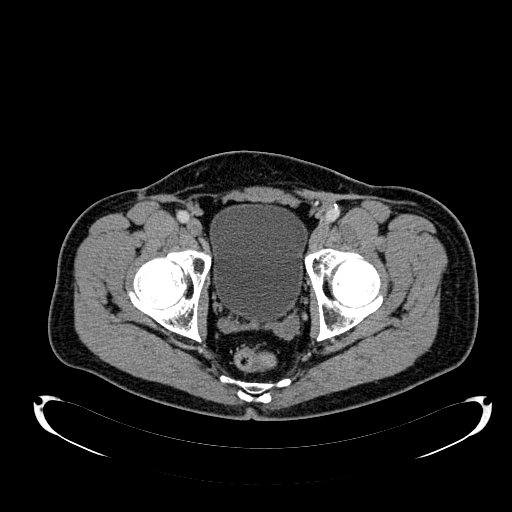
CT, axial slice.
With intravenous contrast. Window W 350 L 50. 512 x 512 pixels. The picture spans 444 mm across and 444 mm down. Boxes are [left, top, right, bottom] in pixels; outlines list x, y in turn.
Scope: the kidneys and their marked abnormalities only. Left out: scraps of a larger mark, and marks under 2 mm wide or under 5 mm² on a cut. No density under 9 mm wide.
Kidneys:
No kidney is on this slice, which lies about 16 cm below the level of the kidneys.